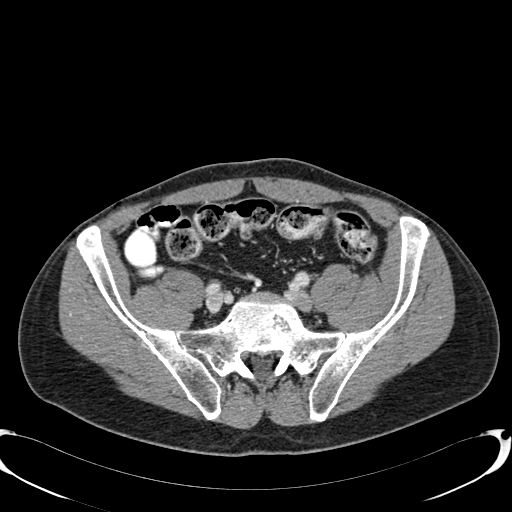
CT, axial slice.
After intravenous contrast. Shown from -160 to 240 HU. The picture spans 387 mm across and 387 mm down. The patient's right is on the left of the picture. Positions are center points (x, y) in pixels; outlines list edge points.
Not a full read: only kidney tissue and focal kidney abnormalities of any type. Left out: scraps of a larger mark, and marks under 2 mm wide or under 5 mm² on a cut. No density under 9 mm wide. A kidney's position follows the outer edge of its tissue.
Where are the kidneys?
The slice lies below the level of the kidney, by about 12 cm; no kidney tissue is cut.
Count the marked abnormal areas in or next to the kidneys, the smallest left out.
None.